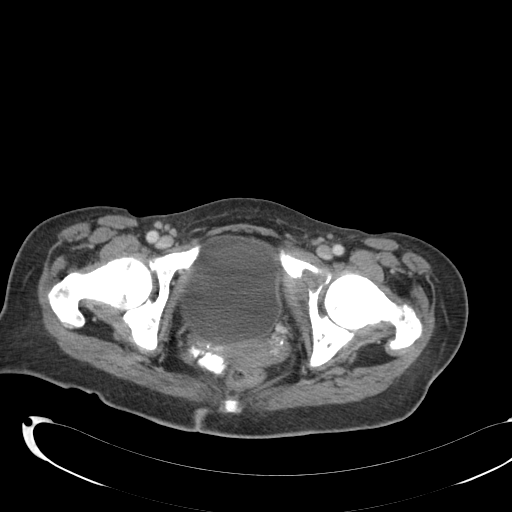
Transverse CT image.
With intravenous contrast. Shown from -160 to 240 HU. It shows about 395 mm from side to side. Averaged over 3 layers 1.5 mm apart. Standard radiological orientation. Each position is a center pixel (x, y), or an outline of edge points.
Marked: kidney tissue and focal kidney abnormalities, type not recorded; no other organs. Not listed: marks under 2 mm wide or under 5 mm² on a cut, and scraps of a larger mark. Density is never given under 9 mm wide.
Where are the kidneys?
No kidney is on this slice, which lies roughly 15 cm below the level of the kidneys.
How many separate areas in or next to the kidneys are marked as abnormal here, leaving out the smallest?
None.